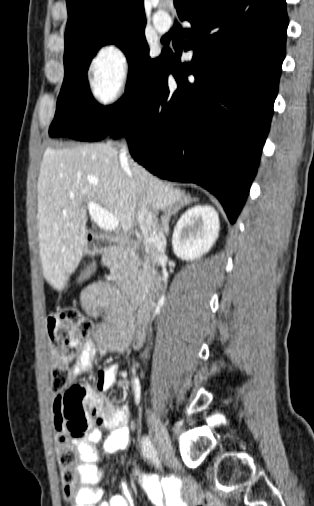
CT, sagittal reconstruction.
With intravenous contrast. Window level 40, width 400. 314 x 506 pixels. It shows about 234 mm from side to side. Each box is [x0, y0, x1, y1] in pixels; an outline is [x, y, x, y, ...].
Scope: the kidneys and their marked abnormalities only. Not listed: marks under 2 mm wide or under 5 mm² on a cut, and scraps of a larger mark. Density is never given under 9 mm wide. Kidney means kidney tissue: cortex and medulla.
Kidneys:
Right kidney tissue: outline [194, 206, 213, 206, 217, 210, 219, 218, 218, 236, 215, 239, 211, 248, 200, 258, 197, 258, 195, 260, 183, 260, 176, 256, 172, 246, 172, 238, 174, 230, 180, 218, 187, 210].
No focal abnormality is recorded in the right kidney on this cut.